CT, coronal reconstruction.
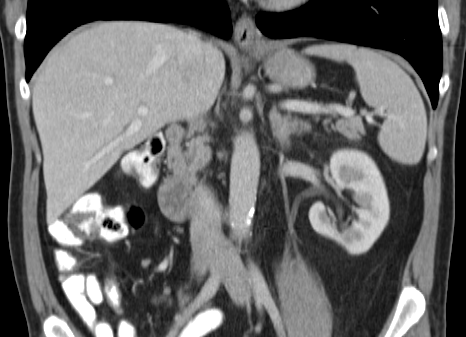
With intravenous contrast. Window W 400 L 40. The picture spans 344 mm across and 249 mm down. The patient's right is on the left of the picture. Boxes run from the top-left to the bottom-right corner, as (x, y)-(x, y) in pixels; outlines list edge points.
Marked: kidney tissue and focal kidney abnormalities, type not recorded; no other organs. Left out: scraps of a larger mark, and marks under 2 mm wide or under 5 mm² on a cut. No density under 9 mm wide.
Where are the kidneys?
No right kidney on this image. Left kidney (307, 146)-(392, 258).
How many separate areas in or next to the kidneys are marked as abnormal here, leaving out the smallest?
None to list on this cut.